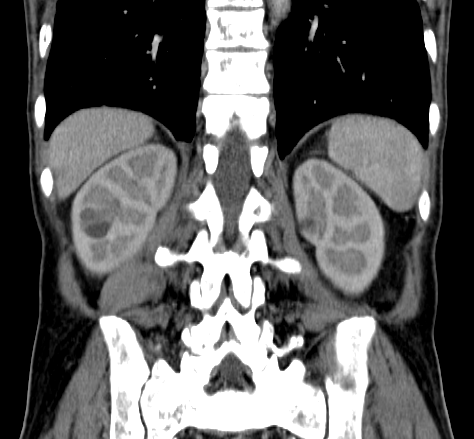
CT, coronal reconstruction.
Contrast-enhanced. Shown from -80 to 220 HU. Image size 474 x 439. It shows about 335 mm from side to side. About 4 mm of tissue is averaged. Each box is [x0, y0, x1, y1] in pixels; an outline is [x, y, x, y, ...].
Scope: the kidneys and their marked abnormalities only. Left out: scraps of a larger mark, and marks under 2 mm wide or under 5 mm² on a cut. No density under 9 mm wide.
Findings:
Right kidney tissue: [70, 140, 179, 277]. Left kidney tissue: outline [308, 159, 324, 159, 339, 170, 342, 170, 366, 191, 377, 206, 379, 214, 382, 219, 382, 223, 384, 225, 383, 262, 371, 284, 361, 291, 354, 293, 345, 292, 332, 284, 327, 278, 321, 274, 316, 260, 316, 248, 301, 235, 301, 231, 305, 227, 309, 228, 313, 224, 313, 222, 308, 220, 305, 223, 302, 223, 296, 220, 296, 210, 293, 198, 293, 185, 296, 169, 300, 164, 304, 163].
| Finding | Site and notes | Size | Density | Location |
|---|---|---|---|---|
| abnormality, right kidney | lateral middle third | 1.9 x 1.3 cm | about 15 HU inside, near water density | [84, 220, 112, 240] |
| abnormality, left kidney | seen only at its margin on this cut | - | - | [294, 219, 314, 233] |